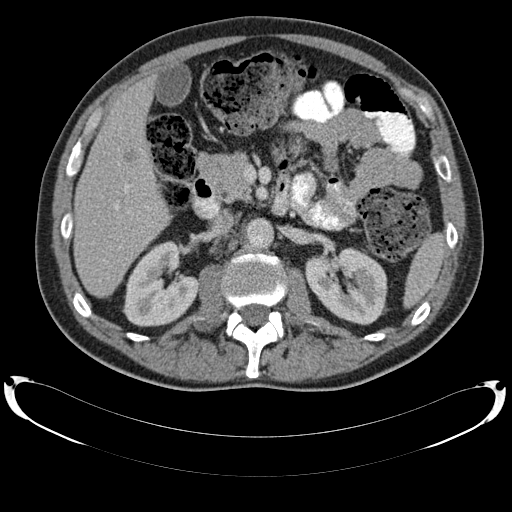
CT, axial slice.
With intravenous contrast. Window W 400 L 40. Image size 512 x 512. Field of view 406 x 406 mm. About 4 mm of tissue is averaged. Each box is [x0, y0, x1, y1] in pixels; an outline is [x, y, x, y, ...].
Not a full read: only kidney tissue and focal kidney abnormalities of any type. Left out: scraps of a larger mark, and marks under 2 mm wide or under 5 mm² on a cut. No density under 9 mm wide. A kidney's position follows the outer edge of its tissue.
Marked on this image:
Right kidney tissue: outline [165, 242, 172, 242, 177, 247, 179, 254, 179, 265, 176, 269, 165, 270, 162, 273, 161, 277, 164, 281, 164, 285, 161, 288, 164, 291, 168, 291, 169, 284, 179, 279, 194, 276, 198, 280, 198, 292, 192, 304, 185, 313, 175, 321, 161, 326, 136, 326, 129, 322, 124, 313, 125, 295, 128, 288, 129, 277, 137, 263, 145, 255], at the level of its interpolar region. Left kidney tissue: outline [344, 250, 358, 250, 370, 256, 381, 266, 386, 276, 388, 292, 384, 309, 378, 318, 371, 324, 359, 325, 340, 317, 339, 315, 329, 309, 317, 297, 307, 282, 306, 262, 312, 258, 323, 258, 327, 260, 330, 265, 331, 269, 328, 271, 327, 275, 332, 282, 339, 288, 342, 293, 349, 295, 352, 289, 358, 286, 359, 282, 355, 278, 346, 279, 340, 269, 338, 257, 339, 254], at the level of its interpolar region.
No focal abnormality is recorded in the left kidney on this cut.